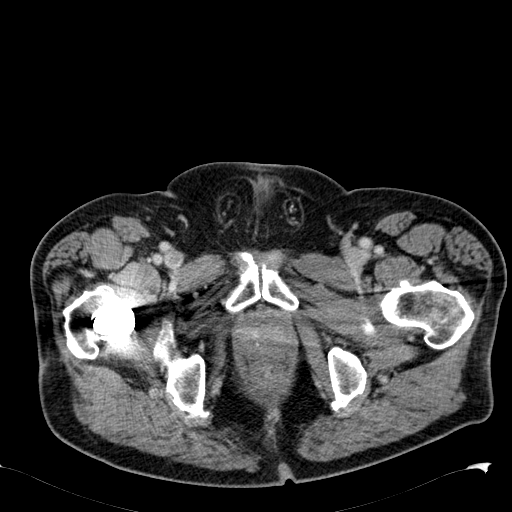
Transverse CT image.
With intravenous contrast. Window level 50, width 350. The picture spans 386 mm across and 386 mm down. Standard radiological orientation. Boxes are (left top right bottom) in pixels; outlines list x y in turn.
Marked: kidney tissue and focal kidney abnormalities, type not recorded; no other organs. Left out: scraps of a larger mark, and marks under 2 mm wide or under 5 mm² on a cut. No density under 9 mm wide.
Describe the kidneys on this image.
This slice is about 17 cm below the level of the kidney and shows no kidney.